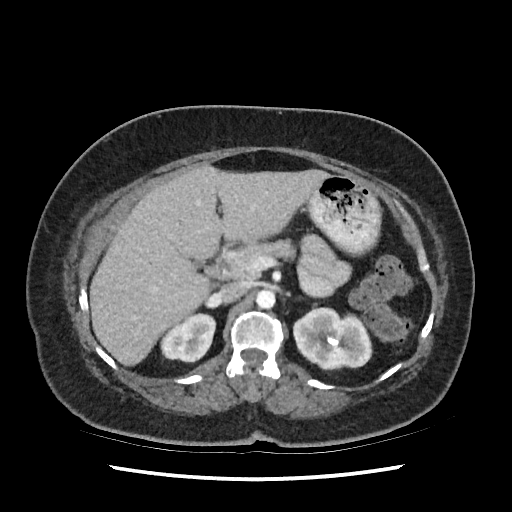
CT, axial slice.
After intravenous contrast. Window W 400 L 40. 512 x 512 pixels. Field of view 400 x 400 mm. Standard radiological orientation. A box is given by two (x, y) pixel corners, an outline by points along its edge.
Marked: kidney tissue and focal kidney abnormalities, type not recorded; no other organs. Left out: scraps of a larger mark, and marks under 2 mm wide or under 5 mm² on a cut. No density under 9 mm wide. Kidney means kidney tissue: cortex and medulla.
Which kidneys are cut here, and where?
Right kidney tissue: outline (197, 314) (211, 316) (216, 323) (215, 332) (212, 336) (211, 346) (207, 350) (205, 355) (200, 360) (195, 362) (169, 360) (168, 358) (166, 358) (163, 355) (163, 350) (161, 349) (161, 342) (163, 341) (166, 333) (173, 326) (182, 323) (189, 316), cut through its upper third. Left kidney tissue: outline (323, 307) (332, 308) (334, 311) (337, 312) (340, 319) (342, 319) (344, 316) (347, 315) (353, 315) (356, 316) (364, 324) (366, 331) (369, 334) (371, 342) (371, 357) (365, 365) (358, 367) (344, 366) (340, 367) (339, 369) (326, 370) (315, 364) (314, 362) (311, 362) (302, 355) (293, 337) (293, 325) (296, 321) (301, 319) (308, 312) (314, 310) (315, 308), at the level of its upper third.
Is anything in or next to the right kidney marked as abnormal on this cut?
No. No focal abnormality is marked in the right kidney on this image.
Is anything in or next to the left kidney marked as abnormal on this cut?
No. No focal abnormality is marked in the left kidney on this image.